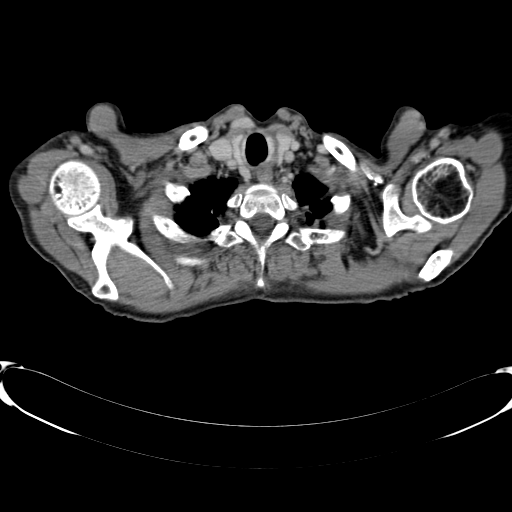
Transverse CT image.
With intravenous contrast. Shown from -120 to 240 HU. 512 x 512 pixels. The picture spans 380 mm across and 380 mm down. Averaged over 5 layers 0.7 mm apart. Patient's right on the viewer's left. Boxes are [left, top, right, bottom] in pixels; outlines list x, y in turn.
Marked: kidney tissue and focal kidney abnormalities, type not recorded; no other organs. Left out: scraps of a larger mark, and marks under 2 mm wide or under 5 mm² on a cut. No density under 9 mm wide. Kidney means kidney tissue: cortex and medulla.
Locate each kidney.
The slice lies above the level of the kidneys, by about 22 cm; no kidney tissue is cut.
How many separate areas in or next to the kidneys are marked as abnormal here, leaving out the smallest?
None.